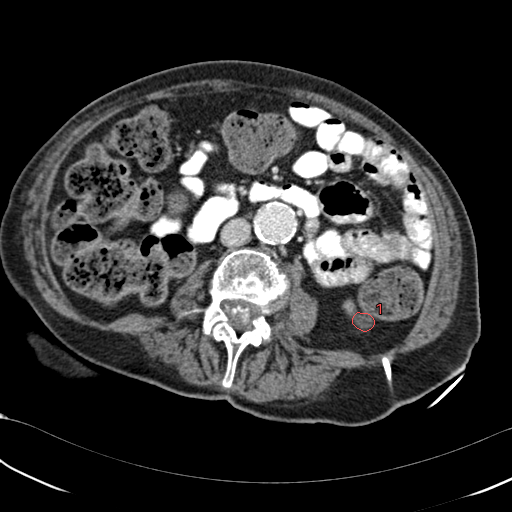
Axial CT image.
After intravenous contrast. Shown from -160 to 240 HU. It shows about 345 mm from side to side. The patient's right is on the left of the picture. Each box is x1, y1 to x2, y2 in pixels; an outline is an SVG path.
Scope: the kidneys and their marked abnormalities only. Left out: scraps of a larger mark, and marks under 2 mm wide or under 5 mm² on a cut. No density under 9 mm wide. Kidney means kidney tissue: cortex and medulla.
The right kidney is not seen on this cut. The left renal parenchyma is at x1=343 y1=300 x2=356 y2=315.
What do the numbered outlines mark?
1. 1.3 x 1.0 cm focal lesion of the left kidney.